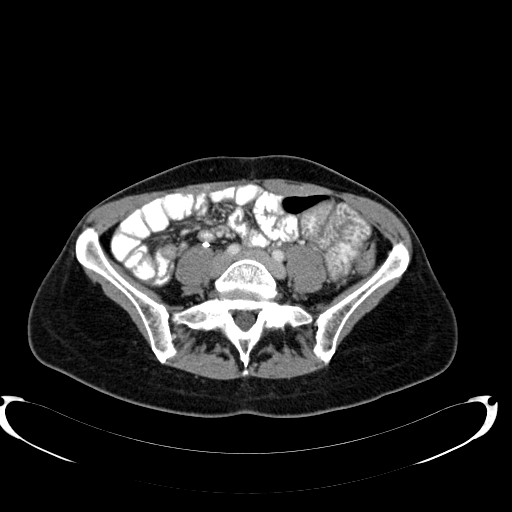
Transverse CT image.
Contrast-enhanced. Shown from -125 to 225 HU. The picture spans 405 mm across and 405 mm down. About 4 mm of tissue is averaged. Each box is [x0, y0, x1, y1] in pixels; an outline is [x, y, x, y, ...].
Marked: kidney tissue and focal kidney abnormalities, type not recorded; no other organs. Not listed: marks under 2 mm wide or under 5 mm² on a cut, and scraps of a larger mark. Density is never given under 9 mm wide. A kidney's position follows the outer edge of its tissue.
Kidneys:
No kidney is on this slice, which lies roughly 6 cm below the level of the kidney.